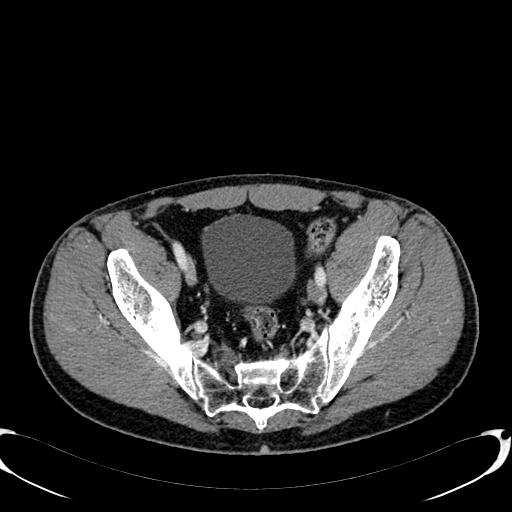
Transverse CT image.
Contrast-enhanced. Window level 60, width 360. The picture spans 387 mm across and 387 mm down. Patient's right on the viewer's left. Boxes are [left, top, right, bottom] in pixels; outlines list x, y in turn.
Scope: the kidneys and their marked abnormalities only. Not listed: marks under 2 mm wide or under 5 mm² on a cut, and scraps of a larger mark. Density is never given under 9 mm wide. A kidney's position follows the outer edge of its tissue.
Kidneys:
The slice lies below the level of the kidney, by about 17 cm; no kidney tissue is cut.